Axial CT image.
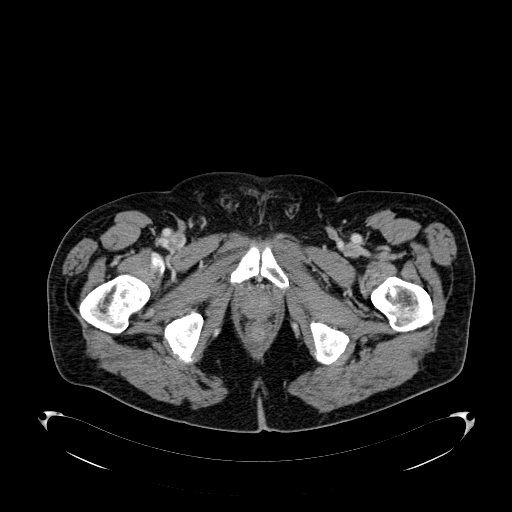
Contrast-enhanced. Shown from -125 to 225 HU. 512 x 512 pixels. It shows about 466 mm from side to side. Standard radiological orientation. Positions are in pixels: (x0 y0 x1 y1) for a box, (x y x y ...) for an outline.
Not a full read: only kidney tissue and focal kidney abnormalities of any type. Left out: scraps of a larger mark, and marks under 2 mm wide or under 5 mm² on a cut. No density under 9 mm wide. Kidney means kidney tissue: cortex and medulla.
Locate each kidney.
This slice is about 25 cm below the level of the kidneys and shows no kidney.
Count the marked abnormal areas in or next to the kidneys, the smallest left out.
None.